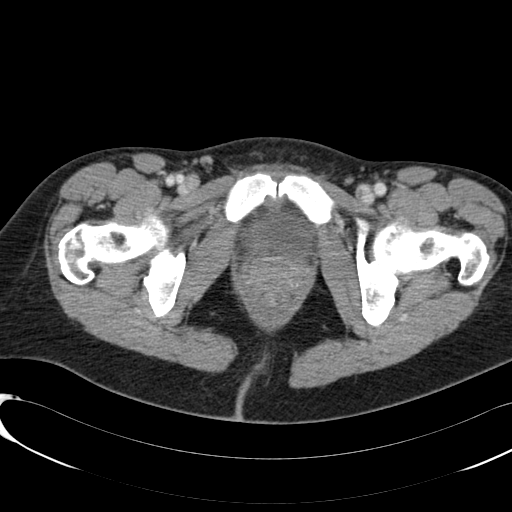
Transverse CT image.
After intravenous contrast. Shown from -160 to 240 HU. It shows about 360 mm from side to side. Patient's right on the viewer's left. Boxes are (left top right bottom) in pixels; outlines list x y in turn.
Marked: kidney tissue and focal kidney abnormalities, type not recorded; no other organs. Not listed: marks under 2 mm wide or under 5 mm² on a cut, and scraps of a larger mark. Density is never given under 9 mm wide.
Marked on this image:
The slice lies below the level of the kidneys, by roughly 18 cm; no kidney tissue is cut.